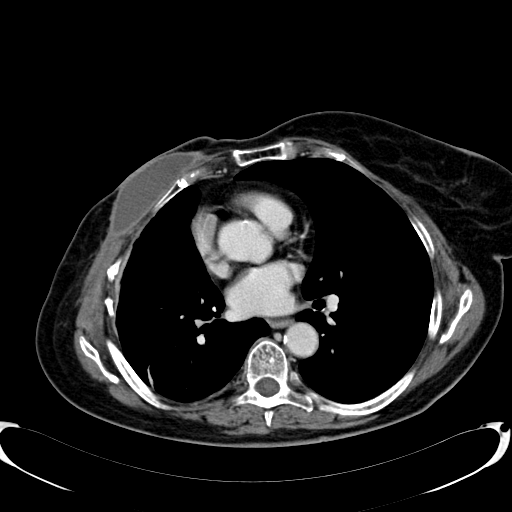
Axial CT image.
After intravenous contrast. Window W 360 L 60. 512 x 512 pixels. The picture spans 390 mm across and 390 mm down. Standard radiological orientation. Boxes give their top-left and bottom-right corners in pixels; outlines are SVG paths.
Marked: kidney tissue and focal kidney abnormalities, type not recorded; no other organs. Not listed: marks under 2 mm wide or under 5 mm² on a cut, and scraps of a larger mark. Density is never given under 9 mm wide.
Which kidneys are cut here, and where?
The slice lies above the level of the kidney, by about 13 cm; no kidney tissue is cut.
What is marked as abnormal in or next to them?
None.